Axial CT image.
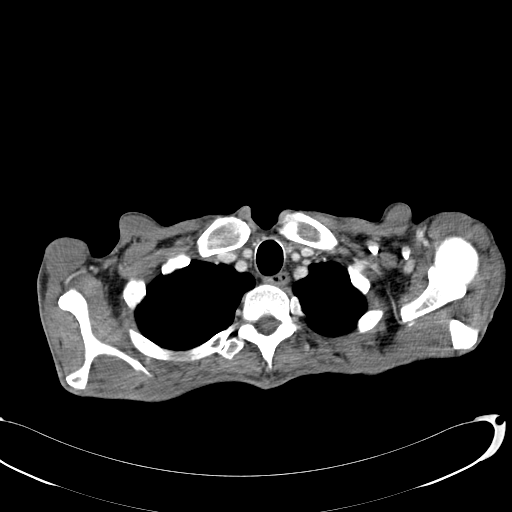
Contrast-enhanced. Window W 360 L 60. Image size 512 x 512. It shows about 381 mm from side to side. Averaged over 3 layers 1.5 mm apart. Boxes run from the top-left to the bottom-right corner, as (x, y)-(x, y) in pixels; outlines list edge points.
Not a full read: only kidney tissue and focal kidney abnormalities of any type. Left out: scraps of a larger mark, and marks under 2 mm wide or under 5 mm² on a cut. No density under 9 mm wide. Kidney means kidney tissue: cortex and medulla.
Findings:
The slice lies above the level of the kidney, by about 30 cm; no kidney tissue is cut.